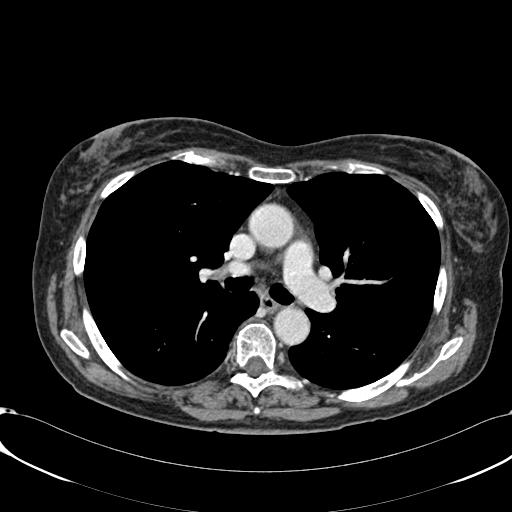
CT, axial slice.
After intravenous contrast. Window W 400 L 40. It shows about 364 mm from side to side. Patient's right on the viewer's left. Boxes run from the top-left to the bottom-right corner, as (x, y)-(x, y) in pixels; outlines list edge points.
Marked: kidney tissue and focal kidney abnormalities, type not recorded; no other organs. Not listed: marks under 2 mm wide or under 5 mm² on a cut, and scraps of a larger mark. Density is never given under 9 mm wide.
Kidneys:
No kidney is on this slice, which lies about 18 cm above the level of the kidneys.